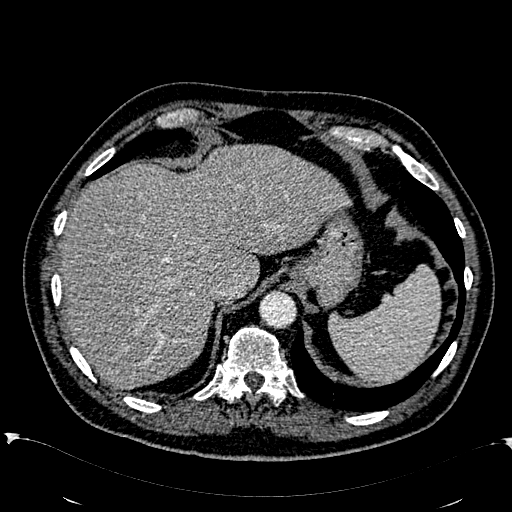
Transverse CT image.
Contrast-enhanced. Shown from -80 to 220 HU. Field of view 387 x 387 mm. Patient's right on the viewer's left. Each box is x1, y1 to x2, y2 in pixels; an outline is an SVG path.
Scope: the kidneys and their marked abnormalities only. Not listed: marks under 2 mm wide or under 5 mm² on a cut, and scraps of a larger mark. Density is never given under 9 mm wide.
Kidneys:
This slice is less than 3 cm above the level of the kidneys and shows no kidney.